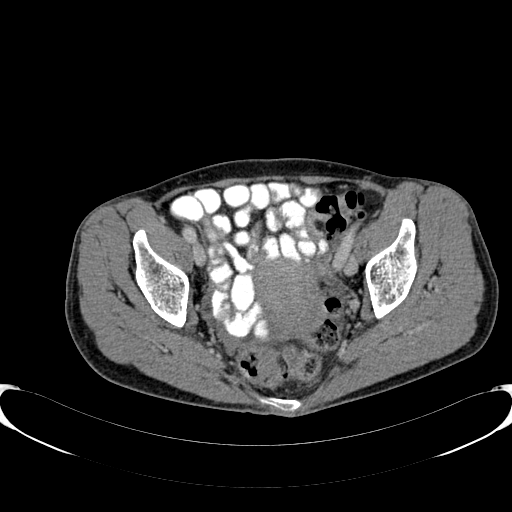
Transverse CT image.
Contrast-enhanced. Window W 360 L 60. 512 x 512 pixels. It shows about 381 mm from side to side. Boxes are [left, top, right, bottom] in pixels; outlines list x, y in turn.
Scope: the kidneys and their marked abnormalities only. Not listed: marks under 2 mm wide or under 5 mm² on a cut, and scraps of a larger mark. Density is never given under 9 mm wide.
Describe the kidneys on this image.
The slice lies below the level of the kidneys, by about 10 cm; no kidney tissue is cut.